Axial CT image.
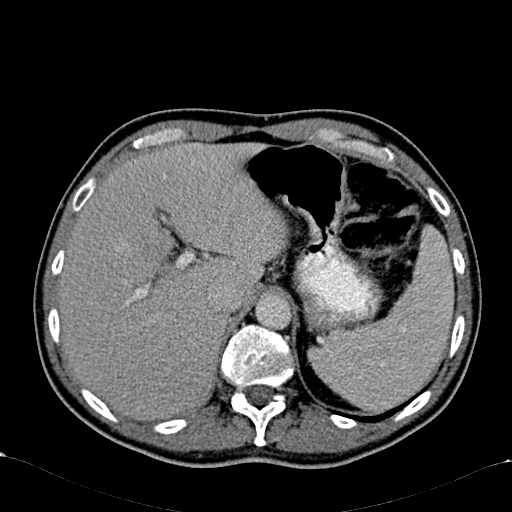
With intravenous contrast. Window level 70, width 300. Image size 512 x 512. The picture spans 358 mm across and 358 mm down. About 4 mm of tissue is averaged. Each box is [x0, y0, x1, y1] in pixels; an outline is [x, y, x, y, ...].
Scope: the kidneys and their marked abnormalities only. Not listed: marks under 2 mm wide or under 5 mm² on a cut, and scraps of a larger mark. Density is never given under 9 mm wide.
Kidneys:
This slice is less than 3 cm above the level of the kidney and shows no kidney.